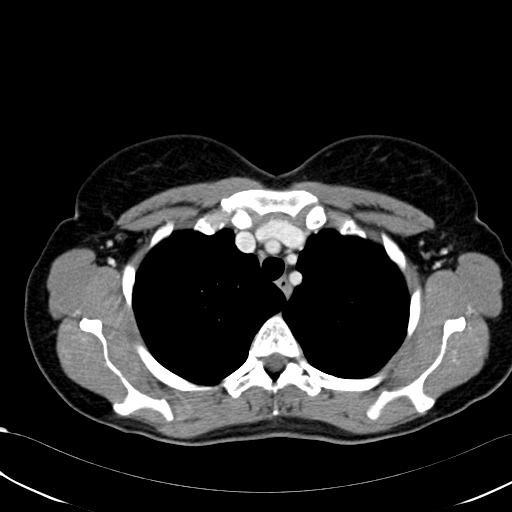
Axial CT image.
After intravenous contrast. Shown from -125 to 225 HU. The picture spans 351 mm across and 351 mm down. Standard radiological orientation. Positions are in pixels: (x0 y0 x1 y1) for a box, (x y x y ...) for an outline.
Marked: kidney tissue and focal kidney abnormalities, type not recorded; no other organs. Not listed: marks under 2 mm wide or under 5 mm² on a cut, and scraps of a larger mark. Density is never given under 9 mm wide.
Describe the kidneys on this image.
No kidney is on this slice, which lies about 19 cm above the level of the kidneys.